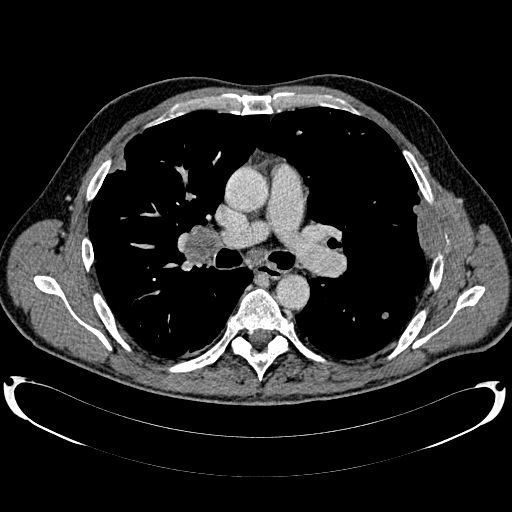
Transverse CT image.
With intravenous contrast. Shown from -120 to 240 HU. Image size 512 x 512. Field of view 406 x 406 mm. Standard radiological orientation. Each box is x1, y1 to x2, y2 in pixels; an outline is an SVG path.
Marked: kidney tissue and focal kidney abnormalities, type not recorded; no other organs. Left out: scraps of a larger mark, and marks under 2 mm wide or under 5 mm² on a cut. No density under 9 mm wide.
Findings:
This slice is roughly 17 cm above the level of the kidneys and shows no kidney.